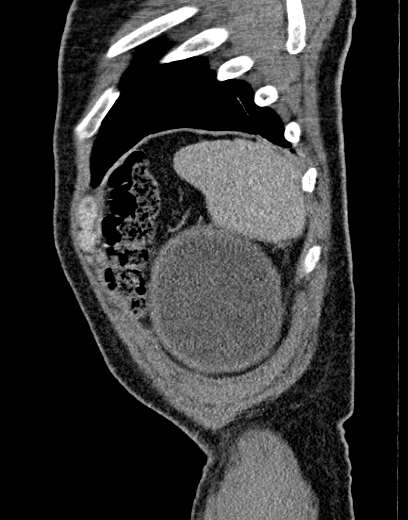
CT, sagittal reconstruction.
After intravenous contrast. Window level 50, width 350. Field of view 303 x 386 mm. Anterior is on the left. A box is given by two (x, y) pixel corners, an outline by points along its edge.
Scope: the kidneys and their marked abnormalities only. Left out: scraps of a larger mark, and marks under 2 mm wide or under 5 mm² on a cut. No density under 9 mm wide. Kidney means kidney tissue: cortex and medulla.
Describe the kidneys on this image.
No left kidney tissue is outlined on this cut, only the abnormality.
- Abnormality of the left kidney, 11.1 x 9.9 cm, outline (198, 229) (208, 229) (224, 233) (244, 243) (266, 261) (275, 273) (278, 281) (282, 313) (282, 324) (280, 332) (273, 345) (253, 365) (244, 370) (208, 371) (199, 368) (192, 368) (188, 364) (178, 361) (166, 347) (158, 333) (152, 328) (155, 319) (154, 302) (152, 299) (152, 294) (149, 286) (152, 273) (159, 262) (163, 252) (176, 238) (183, 233); average density 10 HU.